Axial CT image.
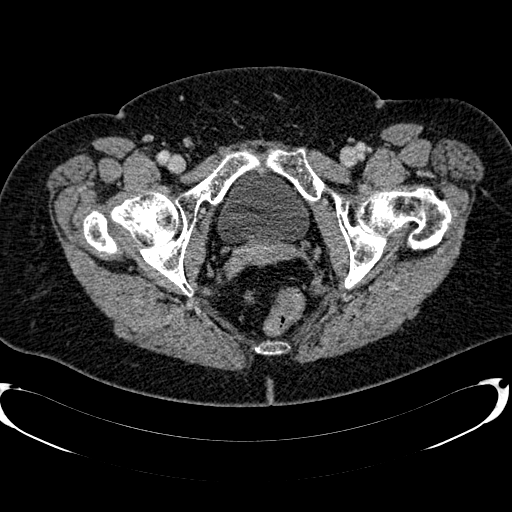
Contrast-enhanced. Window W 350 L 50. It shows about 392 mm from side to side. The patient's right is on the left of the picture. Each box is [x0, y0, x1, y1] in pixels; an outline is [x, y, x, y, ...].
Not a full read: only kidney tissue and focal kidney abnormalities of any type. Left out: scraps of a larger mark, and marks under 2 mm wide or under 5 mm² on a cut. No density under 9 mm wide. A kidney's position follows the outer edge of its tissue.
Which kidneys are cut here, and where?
This slice is about 17 cm below the level of the kidneys and shows no kidney.
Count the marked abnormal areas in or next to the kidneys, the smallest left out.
None.